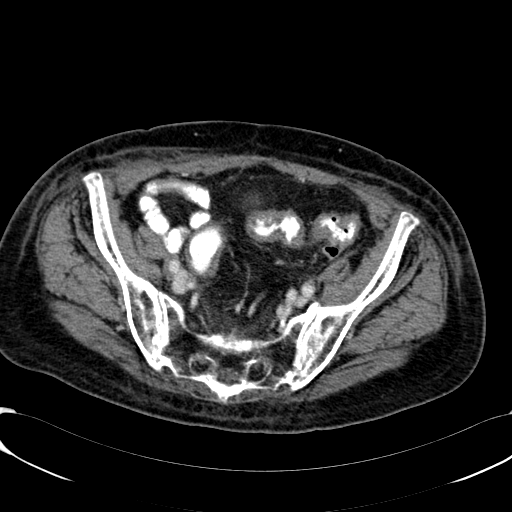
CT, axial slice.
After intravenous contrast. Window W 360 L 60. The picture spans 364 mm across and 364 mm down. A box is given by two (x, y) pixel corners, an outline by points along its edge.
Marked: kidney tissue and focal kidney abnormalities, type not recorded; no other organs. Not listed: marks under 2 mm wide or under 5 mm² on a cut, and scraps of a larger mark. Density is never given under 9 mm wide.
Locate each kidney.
No kidney is on this slice, which lies about 8 cm below the level of the kidneys.
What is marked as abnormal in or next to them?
None.